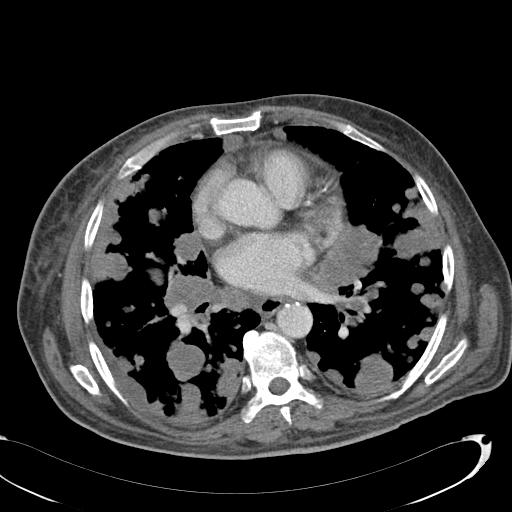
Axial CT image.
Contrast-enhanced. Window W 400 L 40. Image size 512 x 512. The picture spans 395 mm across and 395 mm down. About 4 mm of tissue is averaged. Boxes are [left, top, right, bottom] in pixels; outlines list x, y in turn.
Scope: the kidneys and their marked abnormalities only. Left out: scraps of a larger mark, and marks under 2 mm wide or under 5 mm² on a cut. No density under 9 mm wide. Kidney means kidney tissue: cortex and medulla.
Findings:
This slice is about 10 cm above the level of the kidneys and shows no kidney.